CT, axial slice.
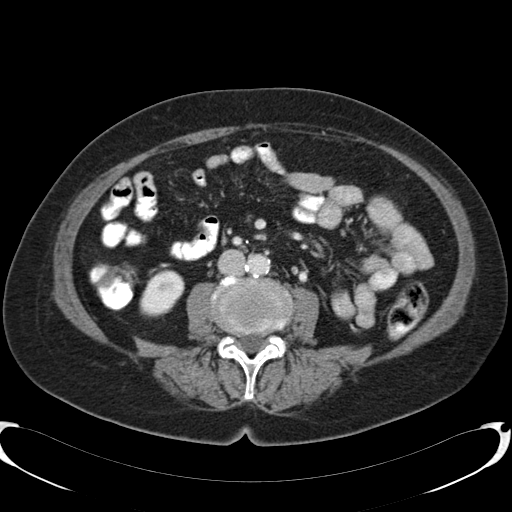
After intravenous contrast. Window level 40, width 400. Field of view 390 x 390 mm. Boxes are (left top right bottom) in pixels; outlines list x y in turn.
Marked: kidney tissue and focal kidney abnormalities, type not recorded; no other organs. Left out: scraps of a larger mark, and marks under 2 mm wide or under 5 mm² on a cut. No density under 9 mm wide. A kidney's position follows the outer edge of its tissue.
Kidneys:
Right kidney tissue: outline (165 270 172 270 173 272 179 274 182 280 184 281 184 291 182 292 180 298 177 300 172 309 166 312 165 314 159 316 150 316 143 314 140 310 140 299 143 296 144 290 146 289 148 282 156 274 164 272), at the level of its lower pole. No left kidney on this image.
The right kidney shows no marked focal lesion here.